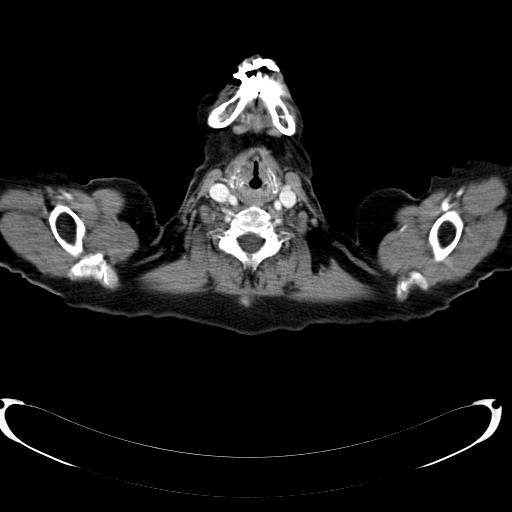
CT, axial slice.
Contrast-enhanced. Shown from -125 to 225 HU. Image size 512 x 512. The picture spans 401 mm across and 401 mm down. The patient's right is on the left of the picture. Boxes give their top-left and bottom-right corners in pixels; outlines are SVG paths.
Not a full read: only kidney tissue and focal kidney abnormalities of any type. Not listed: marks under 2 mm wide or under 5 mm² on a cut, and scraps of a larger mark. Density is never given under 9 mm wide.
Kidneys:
The slice lies above the level of the kidneys, by about 25 cm; no kidney tissue is cut.